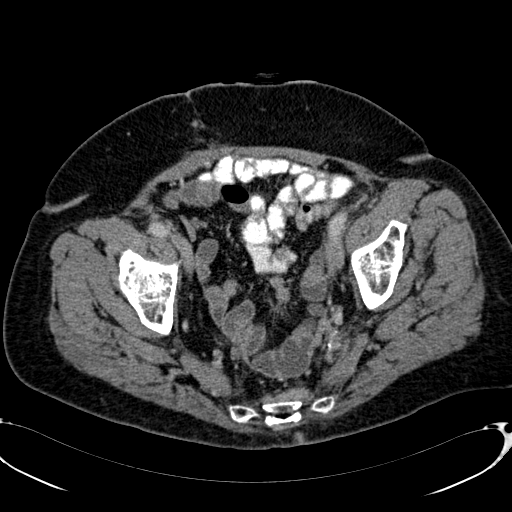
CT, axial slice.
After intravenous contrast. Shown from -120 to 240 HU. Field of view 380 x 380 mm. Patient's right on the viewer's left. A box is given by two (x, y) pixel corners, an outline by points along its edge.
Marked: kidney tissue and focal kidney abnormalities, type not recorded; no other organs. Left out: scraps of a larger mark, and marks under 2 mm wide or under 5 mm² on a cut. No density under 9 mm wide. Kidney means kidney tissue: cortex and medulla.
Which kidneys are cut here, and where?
The slice lies below the level of the kidneys, by about 9 cm; no kidney tissue is cut.
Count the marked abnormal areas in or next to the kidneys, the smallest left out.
None.